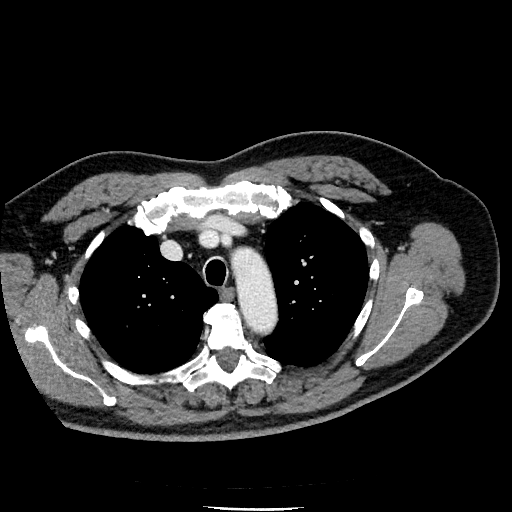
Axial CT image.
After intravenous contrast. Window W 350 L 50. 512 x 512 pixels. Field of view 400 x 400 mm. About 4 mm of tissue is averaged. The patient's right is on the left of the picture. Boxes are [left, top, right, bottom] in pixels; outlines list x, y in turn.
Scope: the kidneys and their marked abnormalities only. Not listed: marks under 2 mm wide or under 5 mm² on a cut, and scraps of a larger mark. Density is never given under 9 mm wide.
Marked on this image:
The slice lies above the level of the kidney, by roughly 18 cm; no kidney tissue is cut.